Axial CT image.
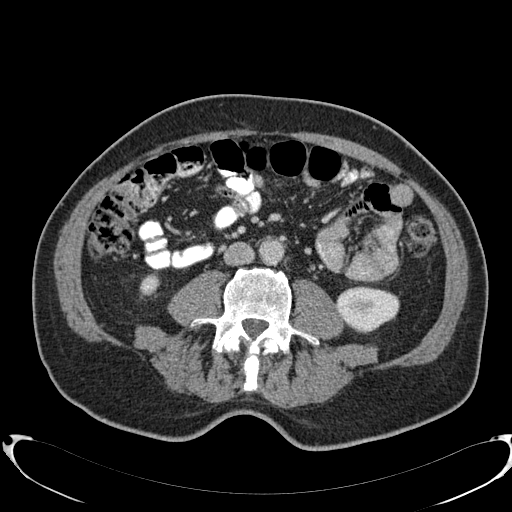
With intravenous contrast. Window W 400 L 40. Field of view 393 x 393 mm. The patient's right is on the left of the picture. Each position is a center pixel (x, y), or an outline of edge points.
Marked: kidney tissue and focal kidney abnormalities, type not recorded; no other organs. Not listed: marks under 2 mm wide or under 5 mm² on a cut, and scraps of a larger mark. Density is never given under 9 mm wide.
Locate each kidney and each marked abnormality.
Right kidney tissue: outline (149, 276) (158, 276) (160, 283) (158, 288) (156, 289) (155, 293) (150, 294) (147, 296) (146, 294) (142, 293) (141, 284) (142, 281) (146, 277); the slice crosses its lower pole. Left kidney tissue: outline (354, 288) (372, 288) (377, 291) (390, 293) (393, 296) (395, 296) (399, 300) (399, 311) (397, 312) (396, 317) (381, 324) (373, 331) (358, 331) (350, 326) (345, 322) (343, 316) (341, 315) (339, 307) (337, 306) (337, 300) (339, 299) (341, 293) (346, 292) (348, 289), at the level of its lower pole.
No focal abnormality is recorded in either kidney on this cut.